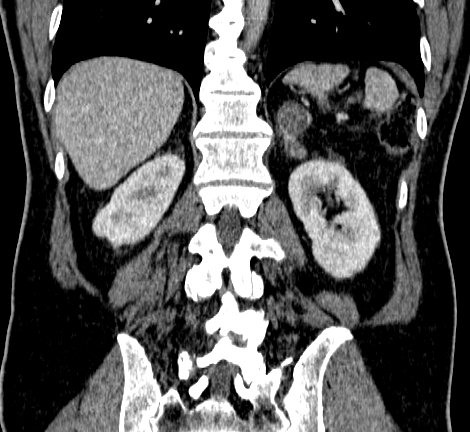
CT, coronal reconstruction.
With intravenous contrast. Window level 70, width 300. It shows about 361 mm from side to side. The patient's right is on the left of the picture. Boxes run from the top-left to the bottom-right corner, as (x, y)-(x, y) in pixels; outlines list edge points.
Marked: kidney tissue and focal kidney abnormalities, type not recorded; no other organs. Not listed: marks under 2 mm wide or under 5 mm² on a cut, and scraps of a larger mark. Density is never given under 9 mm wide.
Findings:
Right kidney (92, 150)-(186, 248). The left renal parenchyma is at (287, 158)-(382, 279).
No focal abnormality is recorded in either kidney on this cut.